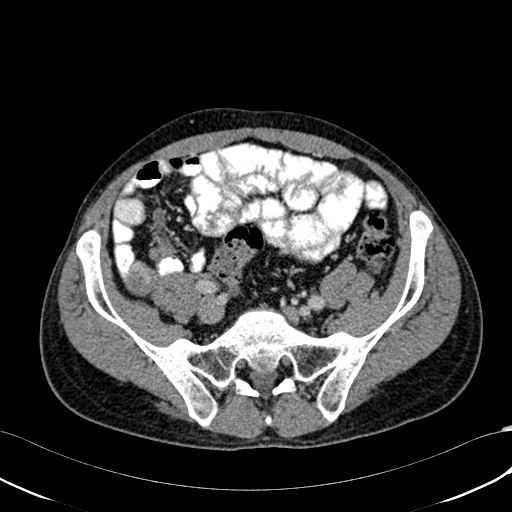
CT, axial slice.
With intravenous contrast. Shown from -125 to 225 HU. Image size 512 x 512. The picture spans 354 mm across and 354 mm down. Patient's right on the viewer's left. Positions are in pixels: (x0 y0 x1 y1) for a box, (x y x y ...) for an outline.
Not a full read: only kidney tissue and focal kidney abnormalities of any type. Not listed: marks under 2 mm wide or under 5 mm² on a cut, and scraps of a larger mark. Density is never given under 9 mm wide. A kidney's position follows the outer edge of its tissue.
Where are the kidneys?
This slice is about 7 cm below the level of the kidneys and shows no kidney.
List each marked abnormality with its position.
None.